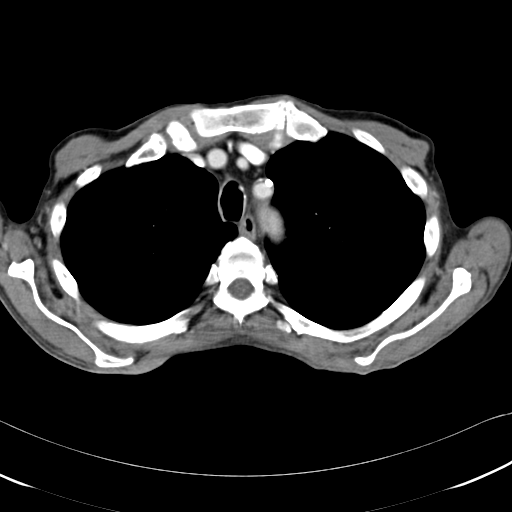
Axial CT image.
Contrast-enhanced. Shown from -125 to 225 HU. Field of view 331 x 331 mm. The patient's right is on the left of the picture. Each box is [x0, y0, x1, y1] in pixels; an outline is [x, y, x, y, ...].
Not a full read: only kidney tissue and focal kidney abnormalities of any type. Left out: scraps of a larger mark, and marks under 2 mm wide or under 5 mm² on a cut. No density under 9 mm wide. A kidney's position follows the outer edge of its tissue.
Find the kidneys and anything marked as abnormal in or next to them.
This slice is about 18 cm above the level of the kidneys and shows no kidney.